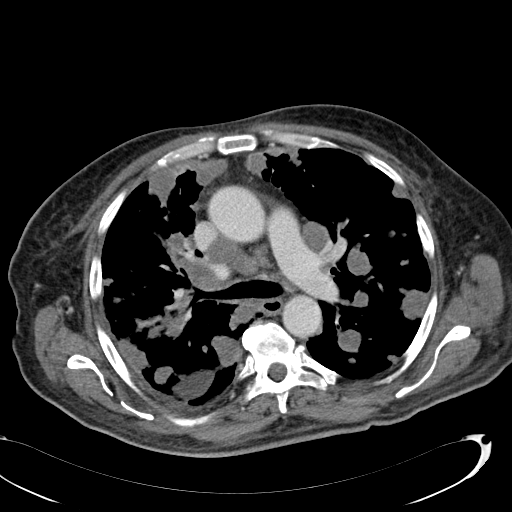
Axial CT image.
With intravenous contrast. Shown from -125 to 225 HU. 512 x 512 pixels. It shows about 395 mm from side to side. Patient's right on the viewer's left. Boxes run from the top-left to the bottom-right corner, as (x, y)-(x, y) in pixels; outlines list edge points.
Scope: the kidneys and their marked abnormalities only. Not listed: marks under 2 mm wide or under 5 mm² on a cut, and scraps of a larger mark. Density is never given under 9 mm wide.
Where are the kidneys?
The slice lies above the level of the kidneys, by roughly 15 cm; no kidney tissue is cut.
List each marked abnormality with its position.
None.